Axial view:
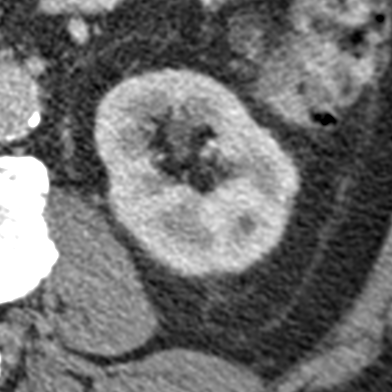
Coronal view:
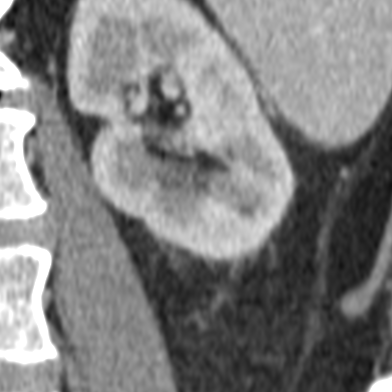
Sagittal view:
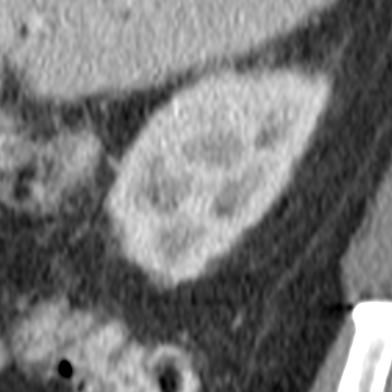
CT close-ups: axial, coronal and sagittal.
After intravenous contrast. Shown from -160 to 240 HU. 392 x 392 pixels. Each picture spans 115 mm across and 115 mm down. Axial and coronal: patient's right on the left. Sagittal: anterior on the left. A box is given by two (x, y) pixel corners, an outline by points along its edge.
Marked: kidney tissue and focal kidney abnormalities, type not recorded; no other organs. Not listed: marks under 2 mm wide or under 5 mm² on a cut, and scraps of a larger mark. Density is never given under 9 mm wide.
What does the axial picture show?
Left kidney tissue: outline (157, 70) (192, 70) (200, 73) (203, 78) (208, 78) (230, 89) (231, 93) (245, 104) (245, 109) (253, 115) (253, 120) (258, 125) (263, 125) (272, 131) (273, 135) (278, 137) (289, 159) (295, 164) (297, 170) (295, 211) (287, 220) (281, 243) (274, 247) (263, 261) (258, 261) (252, 269) (247, 269) (234, 275) (184, 275) (179, 272) (171, 272) (166, 264) (155, 261) (146, 250) (129, 238) (128, 234) (120, 226) (117, 215) (112, 213) (112, 208) (109, 204) (109, 171) (103, 157) (98, 154) (98, 146) (95, 143) (95, 116) (98, 112) (98, 101) (102, 100) (112, 87) (130, 78) (137, 78) (140, 73) (155, 72).
- 5 by 4 mm focal lesion of the left kidney, posterolateral part, at (238, 215)-(258, 235).
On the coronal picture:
Left kidney tissue: outline (79, 0) (185, 0) (191, 3) (225, 40) (231, 55) (244, 70) (245, 76) (251, 81) (256, 92) (259, 107) (269, 121) (272, 132) (283, 146) (289, 167) (295, 177) (294, 193) (289, 200) (279, 228) (256, 253) (234, 264) (209, 262) (193, 254) (184, 253) (169, 244) (159, 242) (149, 231) (146, 224) (122, 212) (115, 203) (109, 200) (103, 189) (98, 185) (93, 152) (96, 136) (103, 128) (104, 123) (78, 110) (71, 102) (68, 94) (70, 25) (76, 14).
Left renal focal lesion, at (239, 202)-(256, 219); under 5 mm on this cut.
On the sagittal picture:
Left kidney tissue: outline (288, 69) (304, 73) (309, 77) (326, 78) (331, 86) (331, 97) (322, 111) (313, 139) (308, 144) (301, 161) (296, 164) (285, 191) (278, 196) (260, 222) (242, 237) (241, 241) (233, 247) (231, 252) (203, 274) (195, 284) (183, 284) (173, 288) (166, 288) (157, 284) (124, 252) (123, 241) (117, 234) (111, 218) (109, 207) (110, 192) (118, 166) (154, 113) (165, 107) (176, 94) (197, 80) (221, 78) (229, 73) (249, 73) (254, 77) (259, 73) (281, 73).
Focal lesion of the left kidney, at (216, 202)-(234, 219); smaller than 5 mm in this plane.
7 by 4 mm focal lesion of the left kidney, posterior part, at (254, 128)-(276, 151).
The focal lesion at (238, 215)-(258, 235) (axial), (239, 202)-(256, 219) (coronal) and (216, 202)-(234, 219) (sagittal) is one and the same: left kidney, posterolateral part, at the junction of the lower pole and interpolar region, 5 x 5 x 4 mm (transverse x AP x craniocaudal).